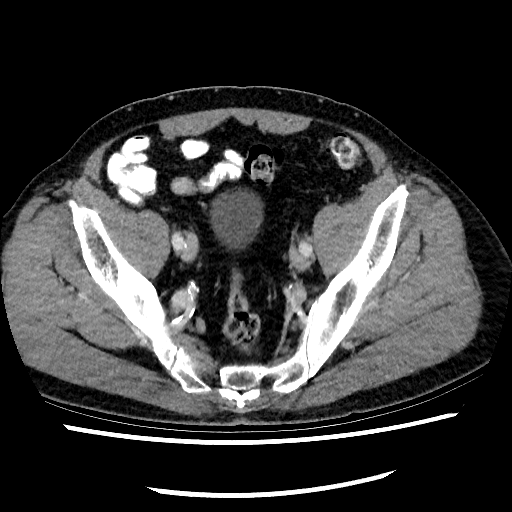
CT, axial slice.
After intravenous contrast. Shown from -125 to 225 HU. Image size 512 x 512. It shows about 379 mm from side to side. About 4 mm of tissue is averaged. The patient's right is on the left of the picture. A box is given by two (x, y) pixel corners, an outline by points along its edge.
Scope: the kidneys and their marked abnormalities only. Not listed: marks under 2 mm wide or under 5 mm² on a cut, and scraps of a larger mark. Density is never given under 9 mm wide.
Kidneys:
The slice lies below the level of the kidneys, by roughly 13 cm; no kidney tissue is cut.